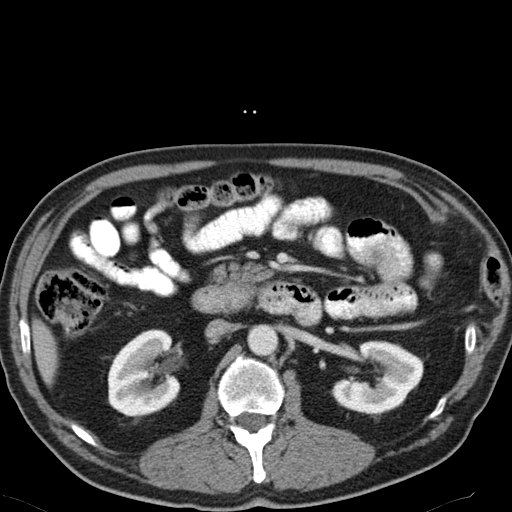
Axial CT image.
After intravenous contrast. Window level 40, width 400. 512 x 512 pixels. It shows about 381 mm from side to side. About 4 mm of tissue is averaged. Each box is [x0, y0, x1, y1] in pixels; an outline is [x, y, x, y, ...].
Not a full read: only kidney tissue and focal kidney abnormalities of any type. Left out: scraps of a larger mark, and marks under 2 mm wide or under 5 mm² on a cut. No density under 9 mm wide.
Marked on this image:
The right renal parenchyma is at [106, 328, 181, 417], at the level of its middle third. Left kidney tissue: [331, 339, 425, 416], at the level of its middle third.
The left kidney shows no marked lesion here.